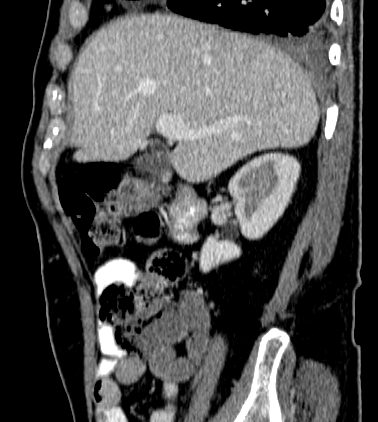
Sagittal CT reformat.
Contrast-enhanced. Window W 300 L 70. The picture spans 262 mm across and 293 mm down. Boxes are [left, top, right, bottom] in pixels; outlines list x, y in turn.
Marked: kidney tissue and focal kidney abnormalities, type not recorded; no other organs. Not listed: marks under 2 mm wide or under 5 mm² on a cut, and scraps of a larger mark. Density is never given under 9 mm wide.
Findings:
Right kidney tissue: in two parts, outline [211, 238, 221, 243, 231, 242, 238, 249, 239, 257, 232, 257, 227, 260, 218, 260, 213, 265, 211, 270, 209, 272, 205, 272, 202, 264, 202, 253, 204, 250, 204, 247] and outline [274, 151, 279, 151, 288, 156, 291, 156, 296, 160, 298, 165, 296, 179, 290, 191, 286, 205, 282, 209, 271, 227, 257, 238, 246, 238, 242, 233, 241, 226, 238, 222, 237, 215, 235, 212, 238, 201, 230, 192, 230, 186, 233, 178, 238, 171, 245, 165, 259, 156, 269, 154].
No focal abnormality is marked in the right kidney on this image.